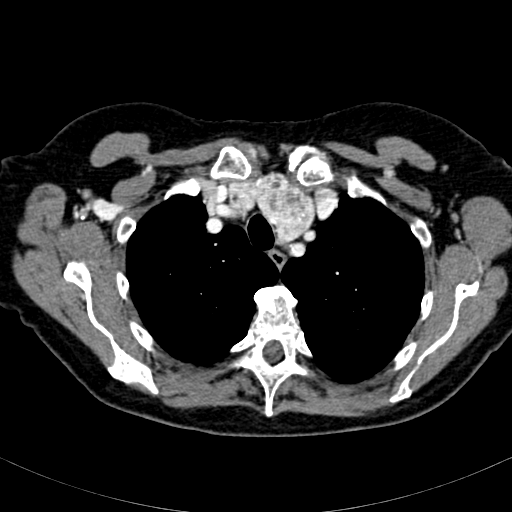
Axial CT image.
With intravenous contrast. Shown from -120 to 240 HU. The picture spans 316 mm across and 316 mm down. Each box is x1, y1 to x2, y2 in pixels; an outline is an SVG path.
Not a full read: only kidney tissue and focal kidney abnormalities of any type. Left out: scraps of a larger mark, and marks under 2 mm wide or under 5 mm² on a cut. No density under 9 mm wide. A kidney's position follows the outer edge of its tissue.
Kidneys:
The slice lies above the level of the kidneys, by about 15 cm; no kidney tissue is cut.